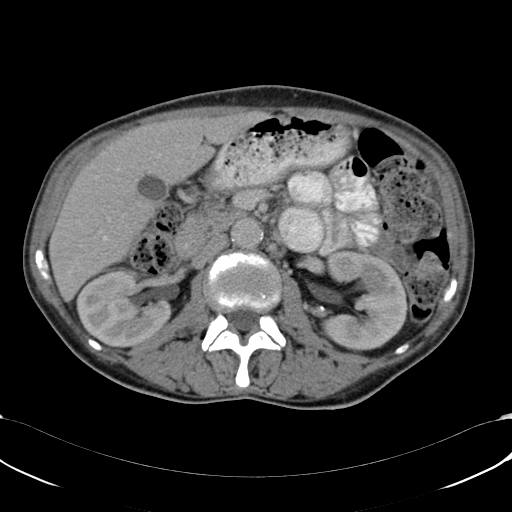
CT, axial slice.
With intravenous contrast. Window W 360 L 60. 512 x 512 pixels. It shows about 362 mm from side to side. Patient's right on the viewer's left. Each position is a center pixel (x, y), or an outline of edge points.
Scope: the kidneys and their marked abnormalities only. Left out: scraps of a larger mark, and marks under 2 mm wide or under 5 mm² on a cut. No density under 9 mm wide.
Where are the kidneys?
Right kidney tissue: outline (112, 272) (128, 272) (131, 274) (132, 278) (136, 282) (135, 288) (127, 296) (127, 298) (131, 303) (138, 307) (142, 314) (144, 314) (149, 309) (150, 305) (160, 300) (168, 302) (171, 306) (171, 317) (168, 319) (163, 328) (148, 340) (131, 346) (113, 347) (101, 341) (87, 331) (85, 328) (78, 314) (78, 309) (76, 305) (78, 295) (86, 284), at the level of its mid portion. Left kidney tissue: outline (339, 252) (360, 253) (375, 256) (387, 263) (397, 274) (402, 283) (407, 300) (406, 319) (396, 335) (391, 338) (387, 343) (375, 349) (351, 349) (339, 345) (326, 336) (323, 327) (323, 323) (325, 321) (334, 318) (338, 315) (347, 315) (359, 320) (362, 320) (366, 319) (369, 314) (367, 310) (364, 309) (359, 312) (354, 310) (354, 300) (361, 295) (367, 293) (366, 290) (361, 283) (357, 279) (352, 278) (347, 281) (340, 281) (332, 275) (329, 269) (329, 257), cut through its mid portion.
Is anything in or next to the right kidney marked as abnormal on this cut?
None to list on this cut.
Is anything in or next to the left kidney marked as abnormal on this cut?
None to list on this cut.